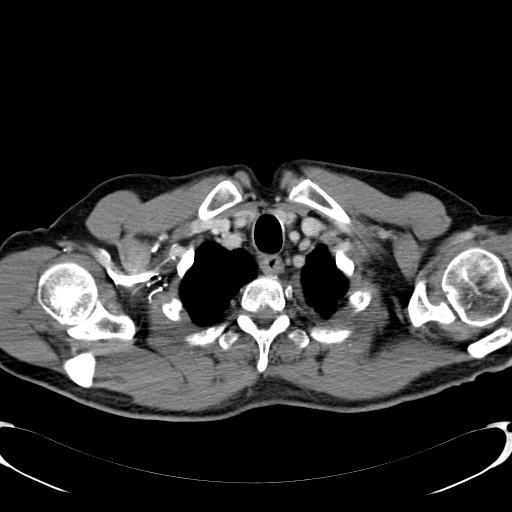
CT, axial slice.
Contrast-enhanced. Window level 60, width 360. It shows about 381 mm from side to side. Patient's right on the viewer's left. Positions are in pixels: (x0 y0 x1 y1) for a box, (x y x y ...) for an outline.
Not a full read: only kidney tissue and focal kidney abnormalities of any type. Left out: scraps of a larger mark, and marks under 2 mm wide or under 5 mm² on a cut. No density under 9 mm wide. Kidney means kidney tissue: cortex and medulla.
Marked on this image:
The slice lies above the level of the kidneys, by roughly 27 cm; no kidney tissue is cut.